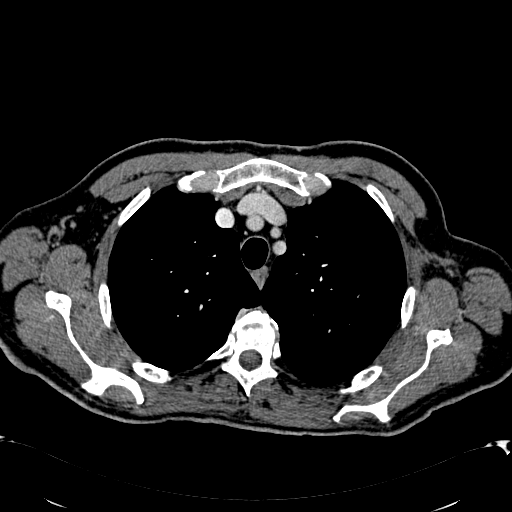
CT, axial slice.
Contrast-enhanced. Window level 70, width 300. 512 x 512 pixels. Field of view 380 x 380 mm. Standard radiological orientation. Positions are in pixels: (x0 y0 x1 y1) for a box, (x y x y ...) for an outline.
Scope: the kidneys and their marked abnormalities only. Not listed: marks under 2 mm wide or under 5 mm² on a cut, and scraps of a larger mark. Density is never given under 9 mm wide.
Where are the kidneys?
The slice lies above the level of the kidneys, by about 20 cm; no kidney tissue is cut.
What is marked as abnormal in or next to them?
None.